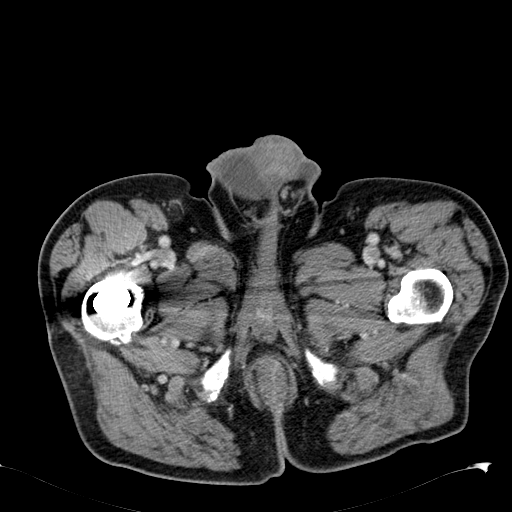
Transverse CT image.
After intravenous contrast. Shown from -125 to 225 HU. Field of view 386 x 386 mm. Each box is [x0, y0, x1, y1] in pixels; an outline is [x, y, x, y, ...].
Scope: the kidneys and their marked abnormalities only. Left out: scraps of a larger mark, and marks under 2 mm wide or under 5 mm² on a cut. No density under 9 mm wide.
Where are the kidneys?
This slice is about 21 cm below the level of the kidney and shows no kidney.
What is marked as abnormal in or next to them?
None.